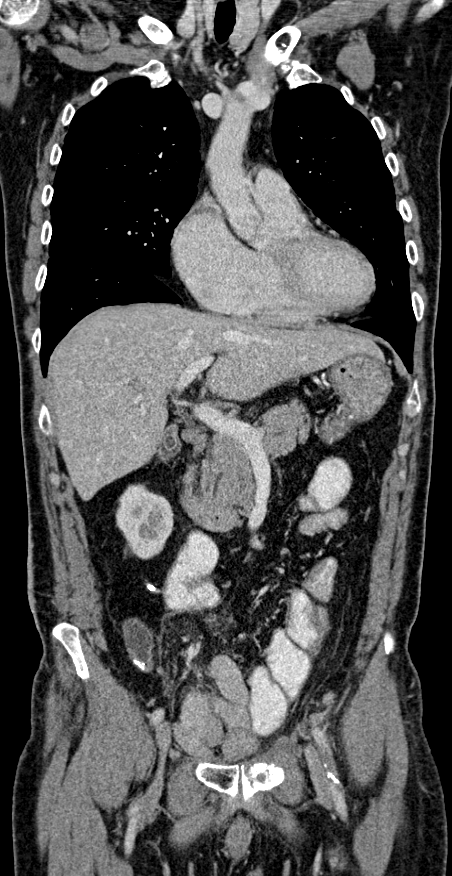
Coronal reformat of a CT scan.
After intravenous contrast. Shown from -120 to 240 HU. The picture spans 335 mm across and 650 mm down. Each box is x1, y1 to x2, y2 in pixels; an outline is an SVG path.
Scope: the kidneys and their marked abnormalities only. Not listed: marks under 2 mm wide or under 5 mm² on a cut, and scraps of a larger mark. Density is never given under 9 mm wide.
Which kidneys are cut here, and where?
Right kidney tissue: outline M130 486H144L148 490L163 497L168 501L169 506L172 510L171 533L168 536L161 552L150 559H141L136 556L132 551L131 547L128 545L125 536L117 525L116 516L117 509L120 505L121 496Z. The left kidney is not seen on this cut.
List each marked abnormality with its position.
- Focal abnormality of the right kidney, lateral lower pole, 13 x 9 mm, at x1=122 y1=542 x2=136 y2=562; attenuation near 0 HU, lower than the kidney tissue beside it (about 140 HU).